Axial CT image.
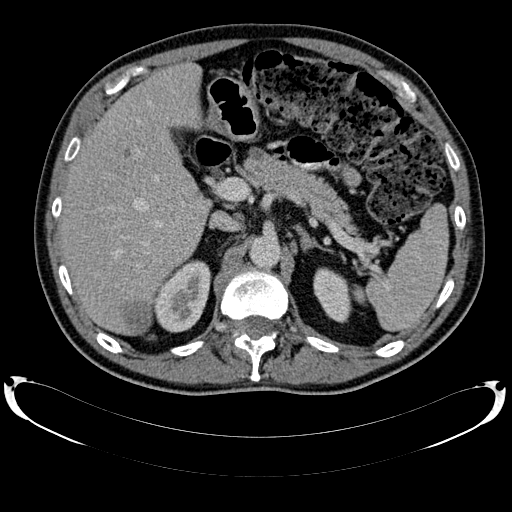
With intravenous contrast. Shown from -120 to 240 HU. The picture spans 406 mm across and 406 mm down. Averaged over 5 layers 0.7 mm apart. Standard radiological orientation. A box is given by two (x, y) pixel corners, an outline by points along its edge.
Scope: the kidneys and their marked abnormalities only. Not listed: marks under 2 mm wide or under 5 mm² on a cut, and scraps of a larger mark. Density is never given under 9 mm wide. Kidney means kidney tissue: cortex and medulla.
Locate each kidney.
Right kidney tissue: outline (194, 261) (202, 261) (206, 263) (211, 270) (210, 290) (205, 309) (199, 320) (188, 330) (184, 330) (181, 332) (166, 331) (167, 330) (162, 326) (156, 317) (156, 298) (164, 285) (172, 276) (178, 273) (183, 267); the slice crosses its upper third. Left kidney tissue: outline (321, 268) (339, 275) (344, 279) (348, 285) (350, 293) (350, 312) (345, 320) (337, 320) (331, 318) (325, 311) (316, 295) (314, 278) (316, 272), at the level of its upper third.
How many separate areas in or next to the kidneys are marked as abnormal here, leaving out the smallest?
None.
No focal abnormality is marked in either kidney on this image.